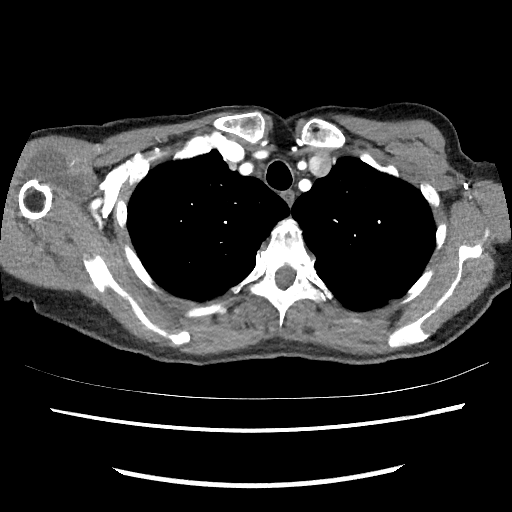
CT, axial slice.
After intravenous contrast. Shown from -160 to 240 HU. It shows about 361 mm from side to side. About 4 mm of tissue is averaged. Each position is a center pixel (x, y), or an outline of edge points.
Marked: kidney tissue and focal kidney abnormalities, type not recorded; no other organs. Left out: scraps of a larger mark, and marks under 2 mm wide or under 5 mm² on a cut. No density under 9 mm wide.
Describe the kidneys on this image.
The slice lies above the level of the kidneys, by roughly 19 cm; no kidney tissue is cut.